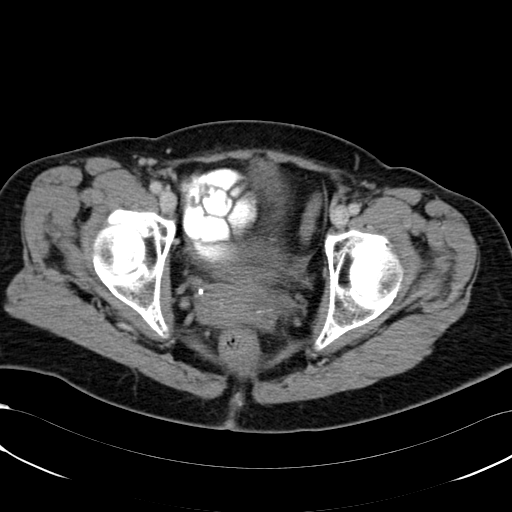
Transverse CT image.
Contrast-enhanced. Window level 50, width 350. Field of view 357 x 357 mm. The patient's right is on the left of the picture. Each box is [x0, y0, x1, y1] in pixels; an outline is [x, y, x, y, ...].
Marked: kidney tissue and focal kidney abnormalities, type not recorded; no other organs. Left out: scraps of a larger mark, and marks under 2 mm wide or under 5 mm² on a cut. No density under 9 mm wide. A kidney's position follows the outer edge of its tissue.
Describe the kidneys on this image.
The slice lies below the level of the kidneys, by roughly 12 cm; no kidney tissue is cut.